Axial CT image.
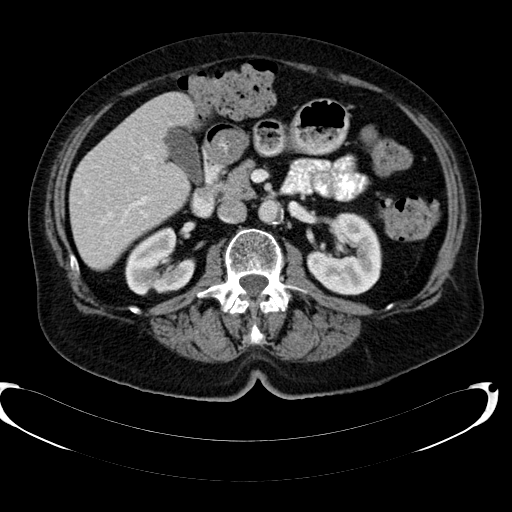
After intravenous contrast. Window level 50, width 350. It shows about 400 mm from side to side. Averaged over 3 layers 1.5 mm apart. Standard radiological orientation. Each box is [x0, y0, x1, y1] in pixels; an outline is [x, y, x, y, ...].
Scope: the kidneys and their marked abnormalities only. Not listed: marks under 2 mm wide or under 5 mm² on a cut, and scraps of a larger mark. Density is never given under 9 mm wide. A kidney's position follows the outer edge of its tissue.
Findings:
Right kidney tissue: [123, 226, 197, 296]. Left kidney [305, 212, 383, 296], cut through its mid portion.
No focal abnormality is marked in either kidney on this image.